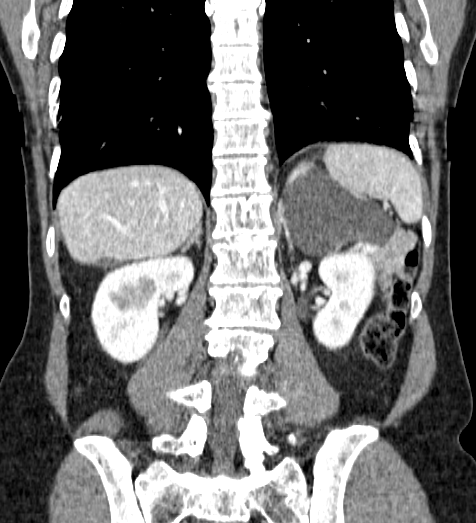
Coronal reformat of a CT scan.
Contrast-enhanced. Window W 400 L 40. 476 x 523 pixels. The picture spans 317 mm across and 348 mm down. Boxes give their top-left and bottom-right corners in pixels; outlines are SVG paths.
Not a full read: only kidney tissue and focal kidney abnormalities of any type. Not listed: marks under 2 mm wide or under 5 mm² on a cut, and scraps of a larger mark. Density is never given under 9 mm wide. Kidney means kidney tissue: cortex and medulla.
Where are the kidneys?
Right kidney tissue: outline M173 257H184L191 264V269L194 272L193 279L190 281L187 288H168L161 295L162 299L156 320L158 323L157 325L160 327L156 331V339L150 344L146 354L139 360H134L130 363L117 360L107 351L99 338L95 326L94 306L99 291L106 279L116 270L124 266H131L133 264H137L142 261H150L152 259H171Z. Left kidney tissue: outline M330 254L357 255L363 259H366L375 273L372 297L369 306L358 322L349 342L344 347H340L338 349H329L320 342H318V339L313 330V323L319 312V309L324 307L331 296L325 281L319 274L322 260L326 255Z.
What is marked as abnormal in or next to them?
No focal abnormality is marked in either kidney on this image.